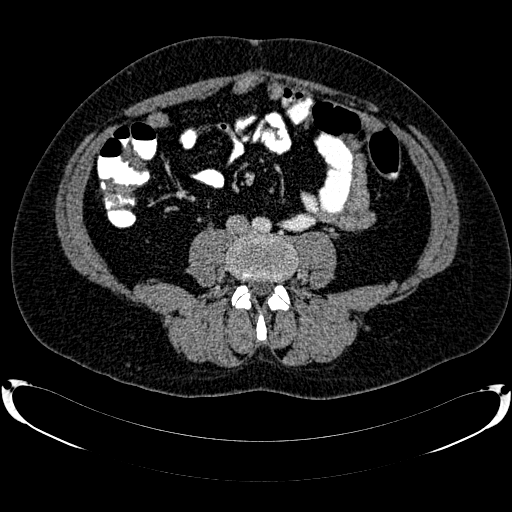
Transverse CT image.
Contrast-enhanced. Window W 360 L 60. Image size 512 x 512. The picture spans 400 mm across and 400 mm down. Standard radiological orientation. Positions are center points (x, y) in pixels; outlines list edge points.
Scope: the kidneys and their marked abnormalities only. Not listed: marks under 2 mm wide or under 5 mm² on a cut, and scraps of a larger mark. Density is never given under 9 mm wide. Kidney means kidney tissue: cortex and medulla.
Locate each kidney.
No kidney is on this slice, which lies less than 3 cm below the level of the kidneys.
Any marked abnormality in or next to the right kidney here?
No.
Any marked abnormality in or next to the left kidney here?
No.